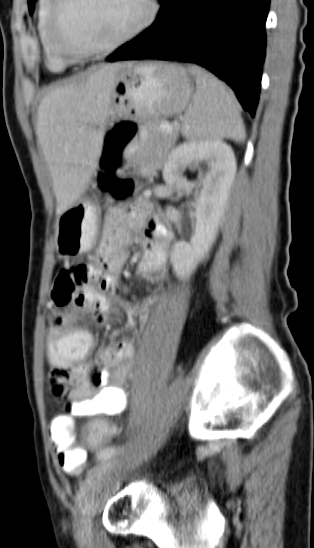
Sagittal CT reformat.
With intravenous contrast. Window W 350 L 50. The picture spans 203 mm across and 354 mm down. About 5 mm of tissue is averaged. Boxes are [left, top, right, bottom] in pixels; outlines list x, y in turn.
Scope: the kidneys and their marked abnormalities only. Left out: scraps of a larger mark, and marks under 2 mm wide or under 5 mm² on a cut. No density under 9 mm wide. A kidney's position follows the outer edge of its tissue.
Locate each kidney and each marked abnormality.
The left renal parenchyma is at [161, 139, 239, 278].
The left kidney shows no marked lesion here.